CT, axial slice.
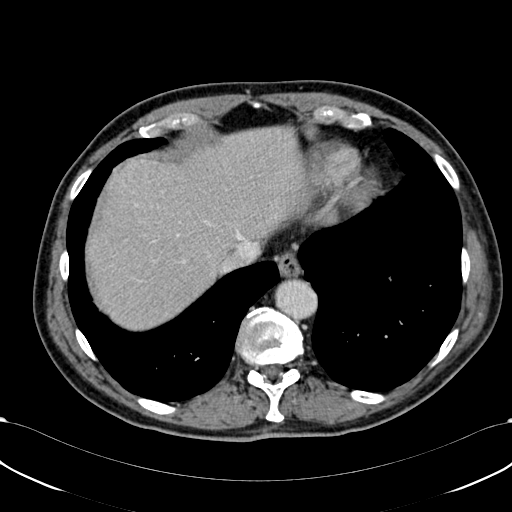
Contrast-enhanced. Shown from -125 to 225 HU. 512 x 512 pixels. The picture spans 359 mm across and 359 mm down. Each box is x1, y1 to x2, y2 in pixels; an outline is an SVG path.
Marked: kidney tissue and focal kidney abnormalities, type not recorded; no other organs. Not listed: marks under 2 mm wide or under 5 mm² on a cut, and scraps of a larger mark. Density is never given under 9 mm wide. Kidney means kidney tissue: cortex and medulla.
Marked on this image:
The slice lies above the level of the kidneys, by roughly 6 cm; no kidney tissue is cut.